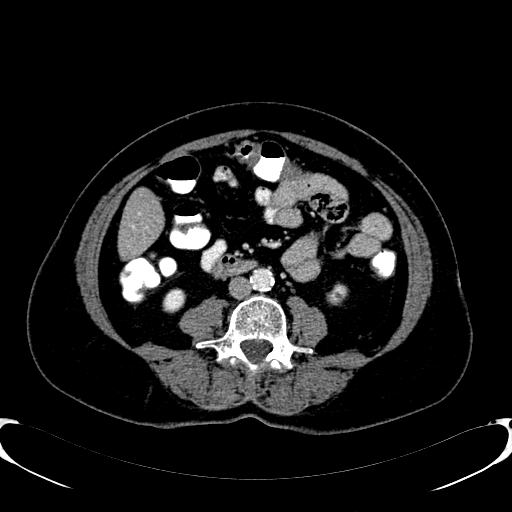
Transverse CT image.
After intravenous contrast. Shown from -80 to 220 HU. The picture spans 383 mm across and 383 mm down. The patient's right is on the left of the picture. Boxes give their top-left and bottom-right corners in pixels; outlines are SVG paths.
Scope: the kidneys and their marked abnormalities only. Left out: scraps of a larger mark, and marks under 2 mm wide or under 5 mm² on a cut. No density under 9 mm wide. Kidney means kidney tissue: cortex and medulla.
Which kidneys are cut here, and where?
Right kidney x1=161 y1=287 x2=187 y2=315; the slice crosses its lower pole. The left renal parenchyma is at x1=324 y1=281 x2=350 y2=307; the slice crosses its lower pole.
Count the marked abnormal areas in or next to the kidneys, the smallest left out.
One.
The left kidney has an abnormality of 6 x 5 mm, at x1=334 y1=291 x2=343 y2=299.
The right kidney shows no marked abnormality here.